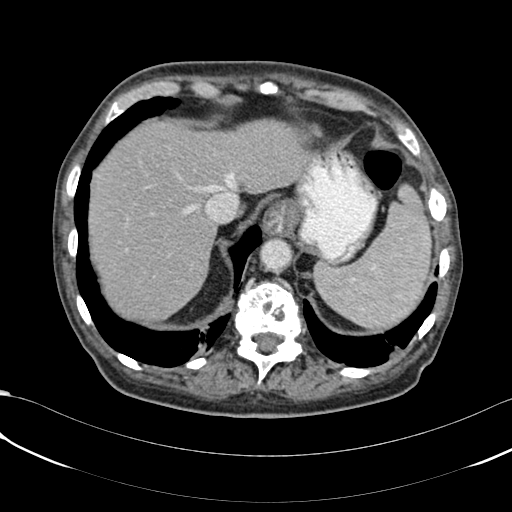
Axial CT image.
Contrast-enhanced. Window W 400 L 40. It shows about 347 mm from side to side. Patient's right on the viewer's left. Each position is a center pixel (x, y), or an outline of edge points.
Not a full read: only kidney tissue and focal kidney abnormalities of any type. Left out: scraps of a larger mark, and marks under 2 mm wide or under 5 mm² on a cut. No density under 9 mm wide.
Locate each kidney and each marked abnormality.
This slice is less than 3 cm above the level of the kidneys and shows no kidney.